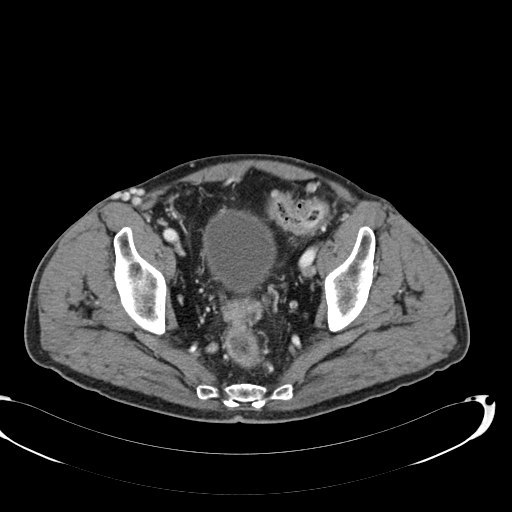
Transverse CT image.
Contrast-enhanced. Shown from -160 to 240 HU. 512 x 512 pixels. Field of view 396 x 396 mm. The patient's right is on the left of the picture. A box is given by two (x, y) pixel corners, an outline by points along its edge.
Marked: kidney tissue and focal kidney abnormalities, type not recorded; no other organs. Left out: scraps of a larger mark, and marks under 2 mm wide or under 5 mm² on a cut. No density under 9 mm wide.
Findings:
This slice is about 12 cm below the level of the kidney and shows no kidney.